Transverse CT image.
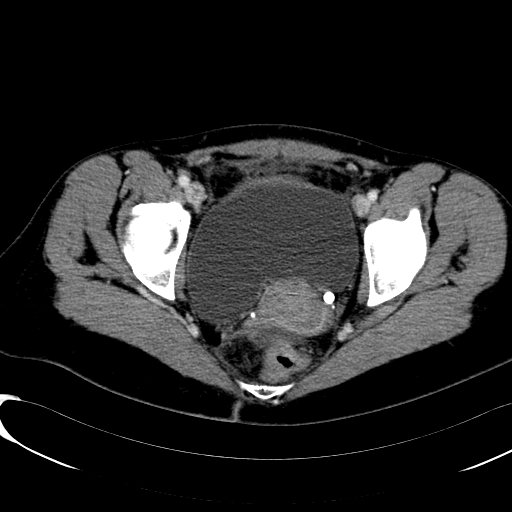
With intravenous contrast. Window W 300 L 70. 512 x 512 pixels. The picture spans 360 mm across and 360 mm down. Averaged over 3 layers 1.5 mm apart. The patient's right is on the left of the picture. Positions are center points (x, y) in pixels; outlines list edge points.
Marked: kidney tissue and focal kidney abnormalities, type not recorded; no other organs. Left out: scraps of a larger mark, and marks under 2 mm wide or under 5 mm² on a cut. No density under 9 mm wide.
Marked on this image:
No kidney is on this slice, which lies roughly 14 cm below the level of the kidneys.